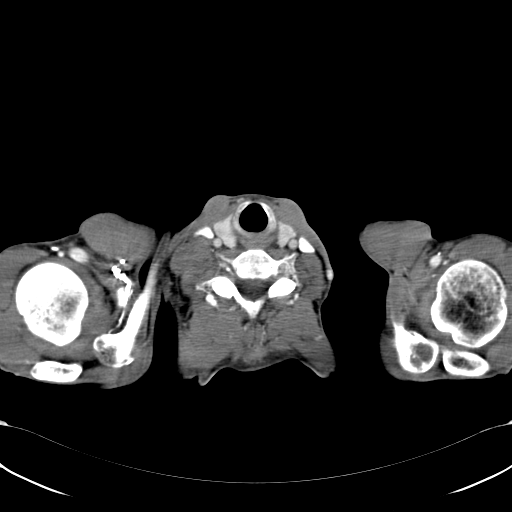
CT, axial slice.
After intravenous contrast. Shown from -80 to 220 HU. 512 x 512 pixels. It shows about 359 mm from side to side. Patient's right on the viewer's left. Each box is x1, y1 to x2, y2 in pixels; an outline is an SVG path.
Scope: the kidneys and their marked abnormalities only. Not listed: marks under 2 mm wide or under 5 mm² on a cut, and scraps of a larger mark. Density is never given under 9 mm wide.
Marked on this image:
This slice is roughly 33 cm above the level of the kidney and shows no kidney.